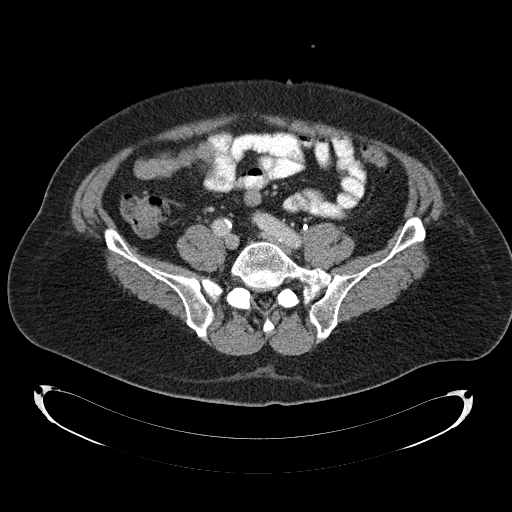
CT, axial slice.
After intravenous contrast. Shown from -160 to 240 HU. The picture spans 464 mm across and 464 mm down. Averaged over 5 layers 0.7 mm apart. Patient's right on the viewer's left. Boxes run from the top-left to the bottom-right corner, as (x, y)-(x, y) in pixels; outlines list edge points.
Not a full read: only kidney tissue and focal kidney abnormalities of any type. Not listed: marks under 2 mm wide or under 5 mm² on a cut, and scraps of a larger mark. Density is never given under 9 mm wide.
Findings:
No kidney is on this slice, which lies roughly 7 cm below the level of the kidneys.